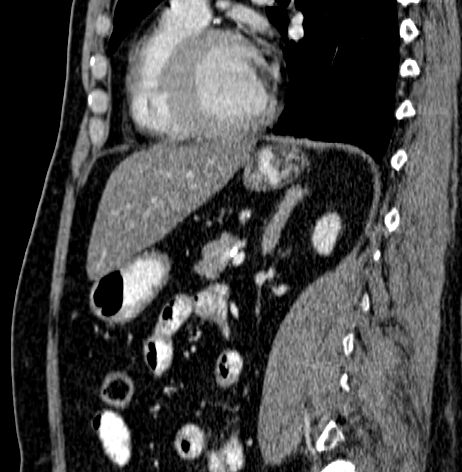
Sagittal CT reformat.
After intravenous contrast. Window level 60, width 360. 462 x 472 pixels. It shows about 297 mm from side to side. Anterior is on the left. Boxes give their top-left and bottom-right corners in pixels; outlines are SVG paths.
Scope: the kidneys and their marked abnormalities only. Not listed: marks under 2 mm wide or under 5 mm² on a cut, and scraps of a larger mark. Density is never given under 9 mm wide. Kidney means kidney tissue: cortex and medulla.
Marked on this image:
Left kidney x1=310 y1=213 x2=343 y2=254.
No abnormality is recorded in the left kidney on this cut.